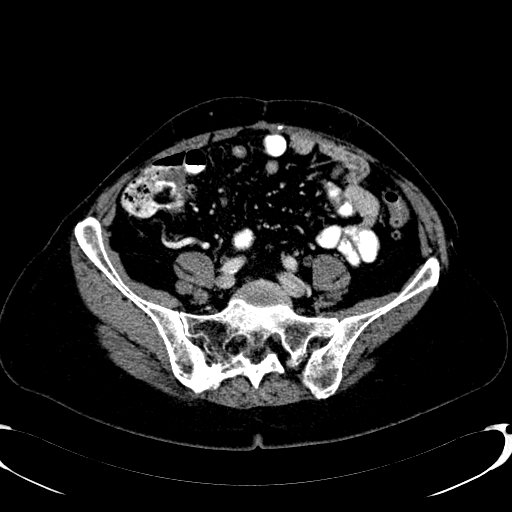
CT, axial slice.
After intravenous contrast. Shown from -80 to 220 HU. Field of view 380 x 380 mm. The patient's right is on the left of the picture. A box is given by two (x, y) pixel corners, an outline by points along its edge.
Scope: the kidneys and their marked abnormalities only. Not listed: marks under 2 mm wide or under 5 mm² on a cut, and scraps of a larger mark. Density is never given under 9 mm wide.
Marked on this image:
The slice lies below the level of the kidneys, by about 6 cm; no kidney tissue is cut.